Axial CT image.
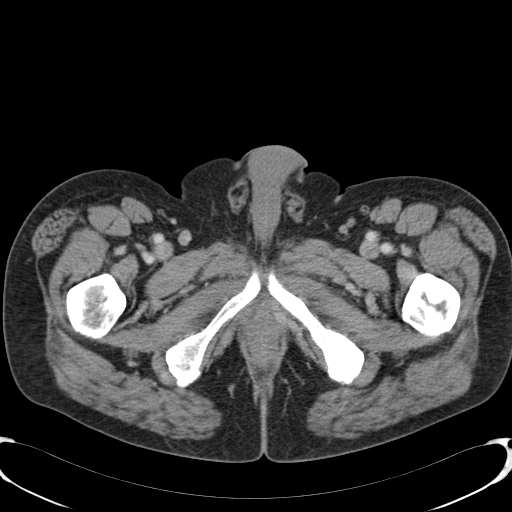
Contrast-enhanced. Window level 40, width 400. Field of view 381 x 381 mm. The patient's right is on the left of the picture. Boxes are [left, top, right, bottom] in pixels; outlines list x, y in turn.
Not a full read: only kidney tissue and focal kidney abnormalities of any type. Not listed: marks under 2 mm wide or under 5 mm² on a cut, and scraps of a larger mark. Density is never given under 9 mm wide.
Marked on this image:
This slice is about 22 cm below the level of the kidneys and shows no kidney.